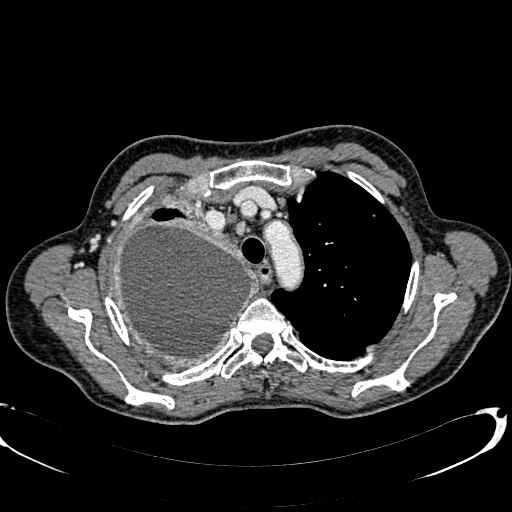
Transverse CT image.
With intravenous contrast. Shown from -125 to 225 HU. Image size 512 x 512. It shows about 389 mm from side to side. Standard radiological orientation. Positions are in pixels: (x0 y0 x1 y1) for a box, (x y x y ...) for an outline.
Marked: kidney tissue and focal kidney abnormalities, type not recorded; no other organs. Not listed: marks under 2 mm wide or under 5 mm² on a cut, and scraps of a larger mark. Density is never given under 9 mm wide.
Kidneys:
The slice lies above the level of the kidney, by about 22 cm; no kidney tissue is cut.